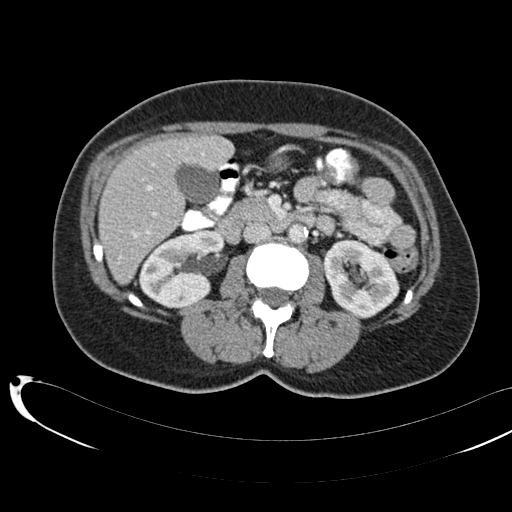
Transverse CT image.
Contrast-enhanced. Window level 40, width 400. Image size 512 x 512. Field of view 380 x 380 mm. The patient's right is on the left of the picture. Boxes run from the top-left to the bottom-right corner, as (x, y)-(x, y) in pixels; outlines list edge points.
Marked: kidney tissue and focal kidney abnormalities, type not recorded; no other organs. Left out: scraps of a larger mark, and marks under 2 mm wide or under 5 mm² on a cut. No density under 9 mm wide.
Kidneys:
Right kidney tissue: outline (197, 231) (209, 231) (220, 236) (223, 239) (222, 249) (217, 252) (201, 251) (188, 255) (182, 259) (182, 264) (179, 267) (174, 268) (172, 270) (171, 274) (175, 278) (180, 274) (201, 275) (208, 280) (209, 291) (203, 297) (189, 304) (187, 307) (163, 306) (163, 304) (148, 296) (142, 289) (140, 284) (142, 268) (150, 255) (161, 245) (172, 239) (200, 232); the slice crosses its interpolar region. Left kidney tissue: outline (350, 240) (364, 244) (367, 248) (369, 248) (382, 257) (393, 270) (397, 282) (399, 284) (398, 294) (395, 299) (379, 312) (370, 316) (359, 316) (345, 307) (341, 306) (335, 300) (331, 286) (328, 281) (327, 273) (324, 268) (326, 255) (331, 248) (337, 242).
No abnormality is recorded in either kidney on this cut.